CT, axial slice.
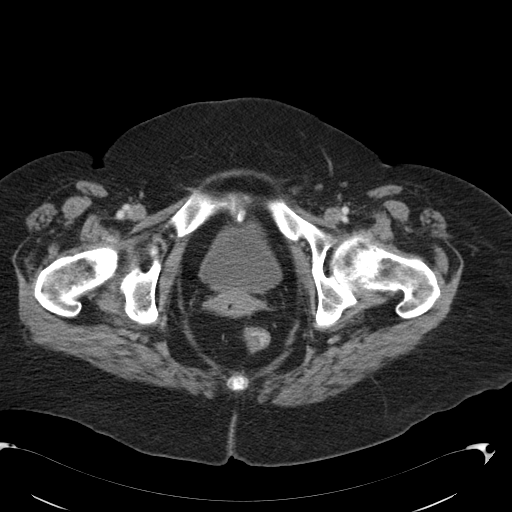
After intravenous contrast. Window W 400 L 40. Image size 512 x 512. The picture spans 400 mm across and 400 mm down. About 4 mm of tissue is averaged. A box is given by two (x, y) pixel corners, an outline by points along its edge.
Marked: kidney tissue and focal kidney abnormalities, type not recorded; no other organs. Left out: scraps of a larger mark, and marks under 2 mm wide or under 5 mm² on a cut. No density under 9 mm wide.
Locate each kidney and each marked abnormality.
The slice lies below the level of the kidneys, by roughly 19 cm; no kidney tissue is cut.